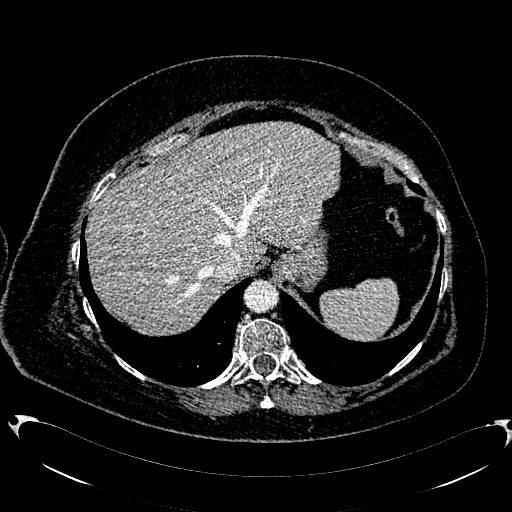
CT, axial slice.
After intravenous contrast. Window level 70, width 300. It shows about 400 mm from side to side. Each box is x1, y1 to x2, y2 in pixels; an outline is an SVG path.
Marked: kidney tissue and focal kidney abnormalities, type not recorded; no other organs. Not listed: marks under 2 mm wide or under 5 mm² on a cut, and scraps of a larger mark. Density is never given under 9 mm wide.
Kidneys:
This slice is roughly 5 cm above the level of the kidneys and shows no kidney.